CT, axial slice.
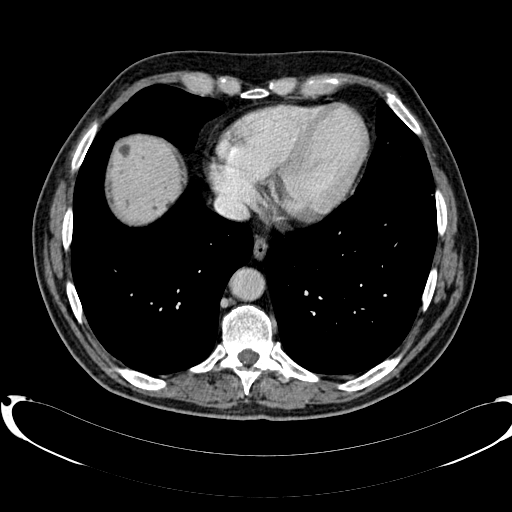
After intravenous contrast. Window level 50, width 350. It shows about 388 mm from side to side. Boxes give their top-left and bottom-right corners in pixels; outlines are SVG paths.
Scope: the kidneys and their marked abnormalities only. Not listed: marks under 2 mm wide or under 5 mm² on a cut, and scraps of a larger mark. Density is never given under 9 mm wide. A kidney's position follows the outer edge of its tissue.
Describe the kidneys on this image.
The slice lies above the level of the kidneys, by about 9 cm; no kidney tissue is cut.